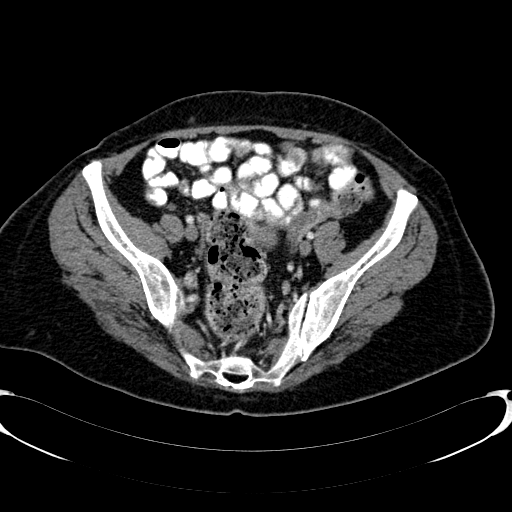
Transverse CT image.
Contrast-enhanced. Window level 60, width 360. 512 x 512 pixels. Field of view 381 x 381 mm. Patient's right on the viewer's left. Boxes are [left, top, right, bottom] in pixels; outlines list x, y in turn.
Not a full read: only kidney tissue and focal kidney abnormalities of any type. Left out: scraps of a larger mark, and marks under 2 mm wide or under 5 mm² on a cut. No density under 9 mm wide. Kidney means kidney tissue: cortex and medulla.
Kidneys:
This slice is about 9 cm below the level of the kidneys and shows no kidney.